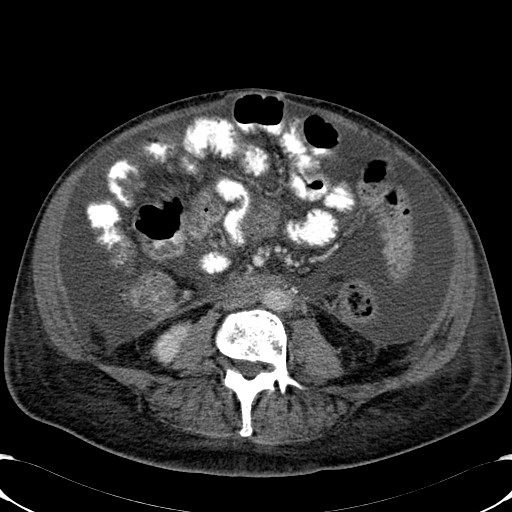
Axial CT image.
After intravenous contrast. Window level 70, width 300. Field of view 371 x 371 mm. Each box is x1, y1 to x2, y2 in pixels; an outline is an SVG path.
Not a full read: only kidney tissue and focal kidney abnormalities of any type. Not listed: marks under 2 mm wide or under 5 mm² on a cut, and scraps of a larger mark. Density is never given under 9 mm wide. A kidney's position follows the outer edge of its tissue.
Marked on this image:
Right kidney tissue: x1=150 y1=320 x2=194 y2=368, at the level of its lower pole. The left kidney ends at about this level.
The right kidney shows no marked abnormality here.